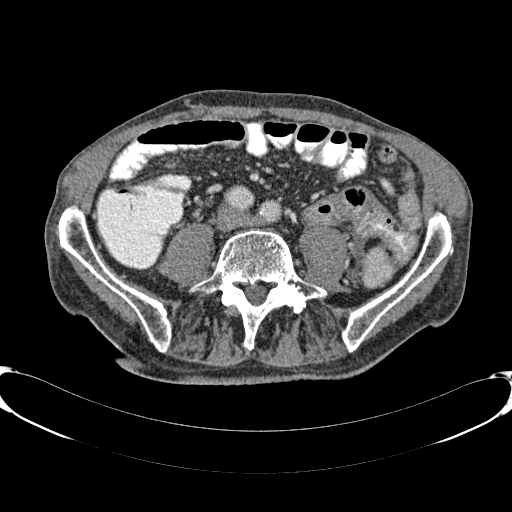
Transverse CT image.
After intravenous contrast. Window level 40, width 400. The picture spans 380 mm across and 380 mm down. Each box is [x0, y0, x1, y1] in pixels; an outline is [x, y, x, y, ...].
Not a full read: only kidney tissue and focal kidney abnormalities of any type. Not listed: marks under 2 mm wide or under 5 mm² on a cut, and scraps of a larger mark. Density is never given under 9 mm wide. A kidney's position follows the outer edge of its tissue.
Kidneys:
The slice lies below the level of the kidneys, by roughly 6 cm; no kidney tissue is cut.